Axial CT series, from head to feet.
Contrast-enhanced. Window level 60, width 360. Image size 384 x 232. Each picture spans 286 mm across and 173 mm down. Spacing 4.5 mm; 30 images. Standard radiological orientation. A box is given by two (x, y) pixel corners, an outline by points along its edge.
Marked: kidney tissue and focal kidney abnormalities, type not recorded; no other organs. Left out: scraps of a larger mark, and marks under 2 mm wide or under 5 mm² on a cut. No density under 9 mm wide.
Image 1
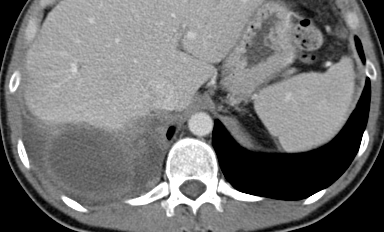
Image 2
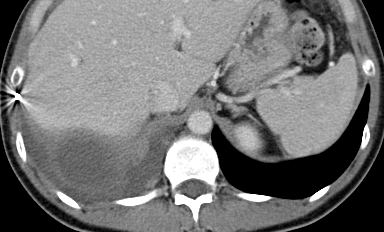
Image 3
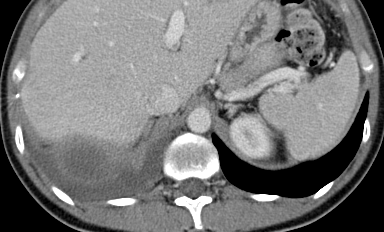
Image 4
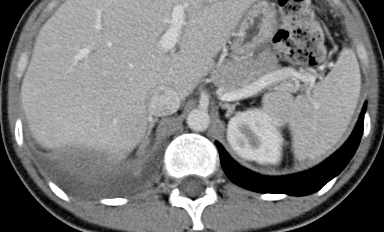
The left kidney comes into view on image 2. The left kidney shows a focal lesion that goes on past image 4.
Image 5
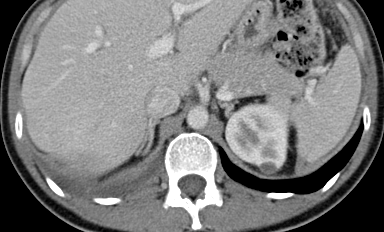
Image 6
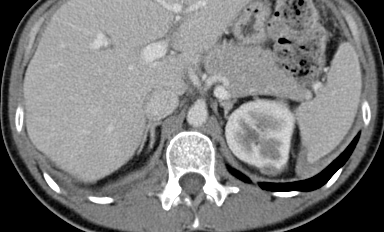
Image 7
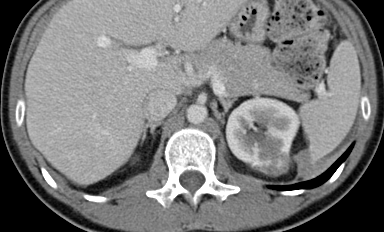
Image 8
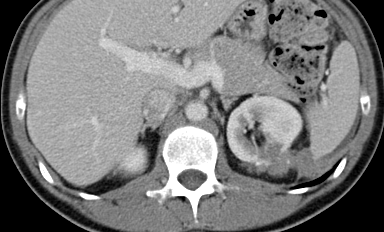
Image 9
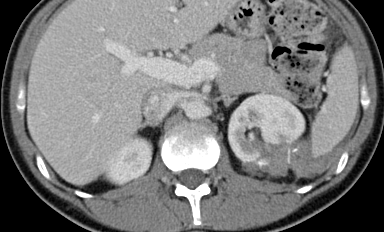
The right kidney comes into view on image 8. Image 9: right kidney (104, 138)-(154, 187) and left kidney outline (256, 95) (280, 96) (278, 97) (289, 102) (301, 114) (304, 120) (304, 129) (301, 135) (292, 144) (267, 145) (263, 149) (261, 156) (256, 161) (245, 163) (236, 156) (232, 149) (228, 139) (229, 124) (231, 117) (243, 103) (248, 98). A focal lesion on the left continues beyond image 9.
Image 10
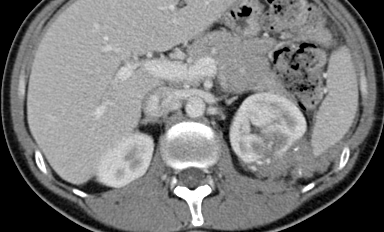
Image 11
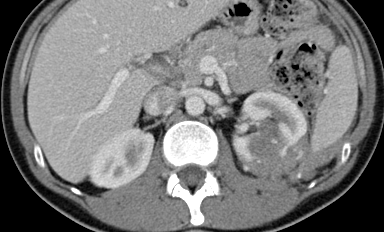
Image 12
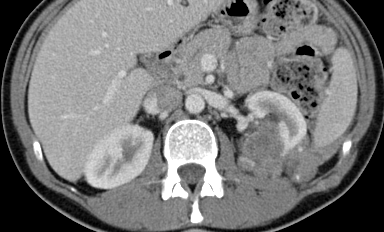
On image 12, right kidney (84, 124)-(155, 191) and left kidney outline (258, 91) (270, 91) (281, 94) (291, 101) (299, 109) (299, 112) (303, 117) (304, 122) (306, 124) (306, 137) (296, 148) (291, 149) (287, 155) (283, 155) (282, 152) (284, 149) (283, 141) (280, 137) (277, 126) (273, 122) (262, 121) (260, 123) (258, 119) (249, 110) (248, 101) (252, 93). The left kidney shows a focal lesion that goes on past image 12.
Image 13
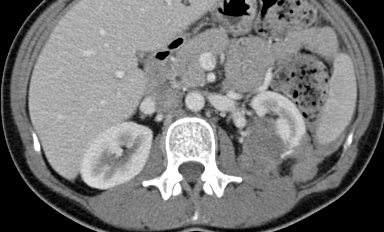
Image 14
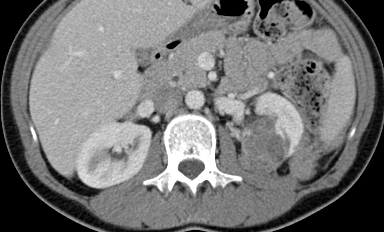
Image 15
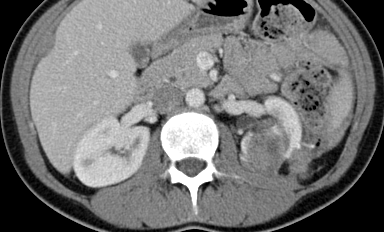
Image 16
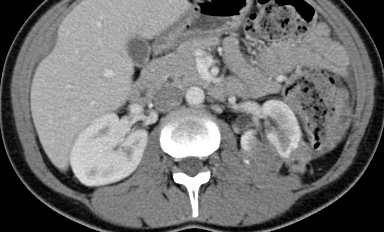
Image 13: right kidney (79, 121)-(154, 191) and left kidney outline (260, 92) (273, 92) (280, 94) (294, 104) (295, 108) (301, 114) (304, 125) (303, 139) (300, 141) (300, 144) (297, 147) (295, 146) (293, 148) (293, 155) (291, 155) (290, 157) (283, 157) (282, 154) (284, 151) (284, 143) (283, 140) (276, 133) (274, 121) (270, 118) (259, 117) (252, 108) (255, 97). A focal lesion on the left continues beyond image 16.
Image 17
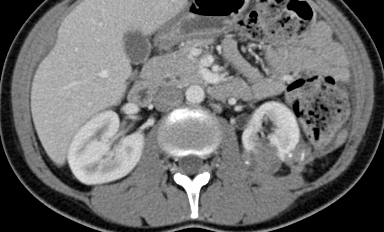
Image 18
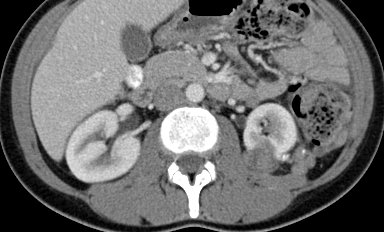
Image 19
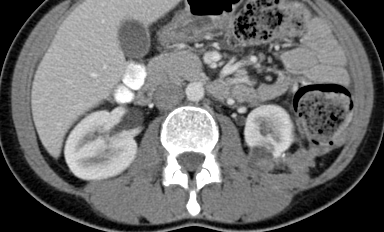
Image 18: right kidney (65, 109)-(142, 185) and left kidney outline (265, 104) (277, 104) (283, 106) (293, 118) (297, 131) (297, 138) (294, 145) (290, 150) (283, 155) (279, 163) (274, 156) (266, 149) (259, 148) (253, 151) (246, 151) (247, 148) (244, 142) (244, 131) (247, 125) (248, 117) (257, 108). The left kidney shows a focal lesion that goes on past image 19.
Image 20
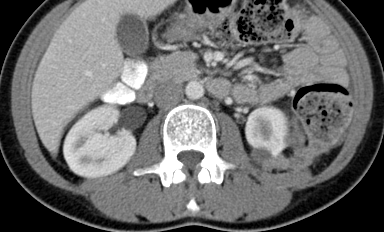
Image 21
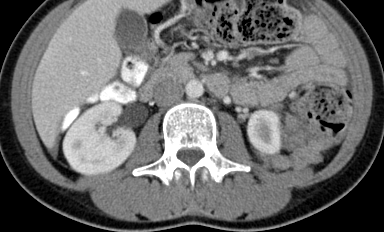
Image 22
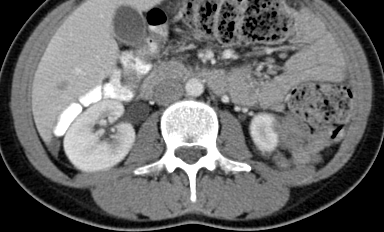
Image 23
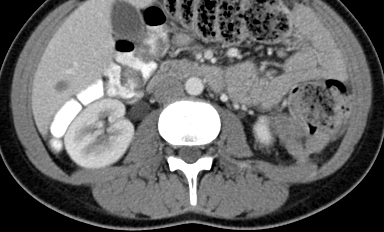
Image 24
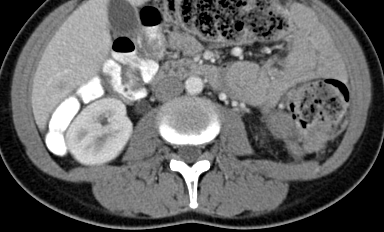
On image 20, right kidney (61, 103)-(138, 179) and left kidney outline (265, 107) (280, 110) (286, 120) (287, 140) (285, 147) (281, 151) (280, 157) (270, 157) (270, 152) (266, 149) (253, 149) (248, 139) (246, 138) (245, 130) (248, 122) (248, 116) (250, 116) (254, 111). The left kidney shows a focal lesion that goes on past image 24. Left kidney: last seen on image 23.
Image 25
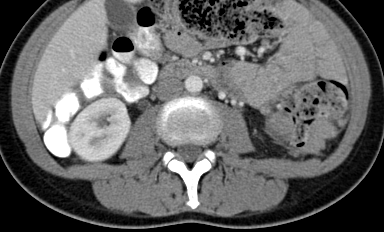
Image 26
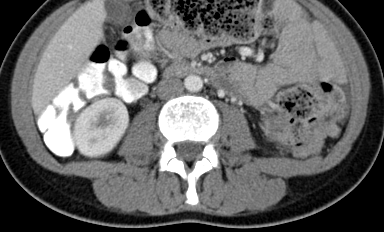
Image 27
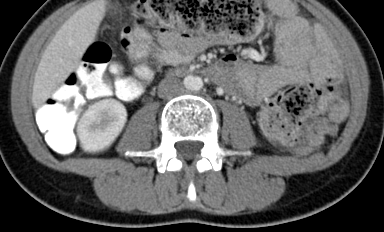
Image 27: right kidney (76, 97)-(128, 153). The left kidney has a focal lesion of 77 x 50 mm, on images 4 to 26, widest on image 12 at outline (261, 121) (274, 122) (277, 125) (280, 136) (283, 140) (284, 150) (282, 153) (284, 155) (287, 155) (290, 149) (295, 148) (308, 136) (310, 139) (310, 144) (314, 145) (315, 147) (325, 147) (327, 145) (329, 146) (332, 144) (340, 146) (332, 156) (320, 165) (317, 170) (318, 172) (310, 181) (294, 183) (290, 180) (290, 177) (286, 175) (285, 172) (284, 172) (279, 178) (275, 179) (256, 176) (250, 171) (244, 170) (239, 166) (238, 156) (242, 151) (245, 139) (258, 127); average density 60 HU, hypodense to the adjacent parenchyma (135 HU).
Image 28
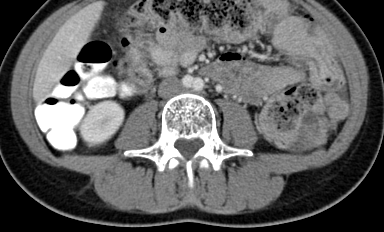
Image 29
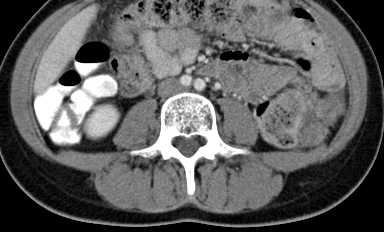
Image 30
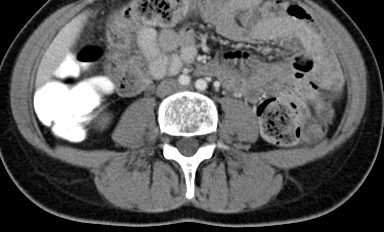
On image 28, right kidney (78, 99)-(125, 146). Images 28 to 30: no focal lesion recorded. Right kidney: last seen on image 29.
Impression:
The right kidney measures about 11 cm from pole to pole (tissue volume about 150 mL), with no marked focal lesions.
Left kidney: about 110 mL of kidney tissue, one marked focal lesion.